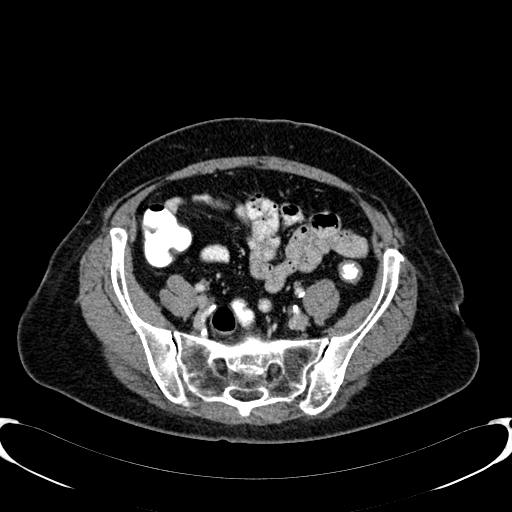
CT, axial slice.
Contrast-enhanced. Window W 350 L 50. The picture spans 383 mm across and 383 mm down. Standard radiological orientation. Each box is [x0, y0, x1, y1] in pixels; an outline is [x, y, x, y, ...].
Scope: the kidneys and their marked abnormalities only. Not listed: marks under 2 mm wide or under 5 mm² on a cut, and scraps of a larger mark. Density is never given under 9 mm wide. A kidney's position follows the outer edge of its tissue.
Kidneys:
This slice is about 7 cm below the level of the kidneys and shows no kidney.